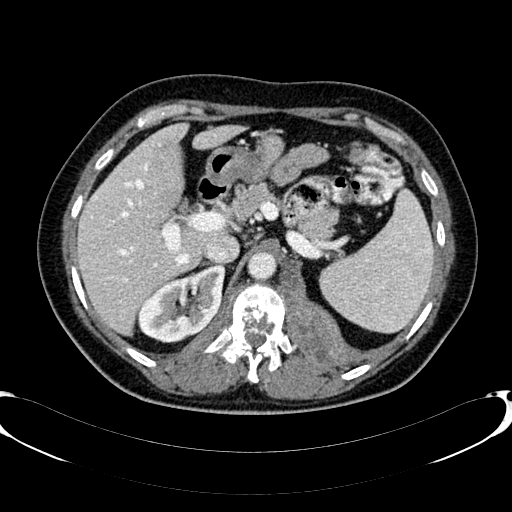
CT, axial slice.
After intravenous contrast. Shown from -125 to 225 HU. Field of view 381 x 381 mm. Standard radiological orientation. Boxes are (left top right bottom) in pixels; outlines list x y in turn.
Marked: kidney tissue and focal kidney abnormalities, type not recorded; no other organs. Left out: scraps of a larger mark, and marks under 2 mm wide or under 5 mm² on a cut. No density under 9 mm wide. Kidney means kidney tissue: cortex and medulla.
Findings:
Right kidney tissue: (137 264 226 344). No left kidney on this image.
No focal abnormality is marked in the right kidney on this image.